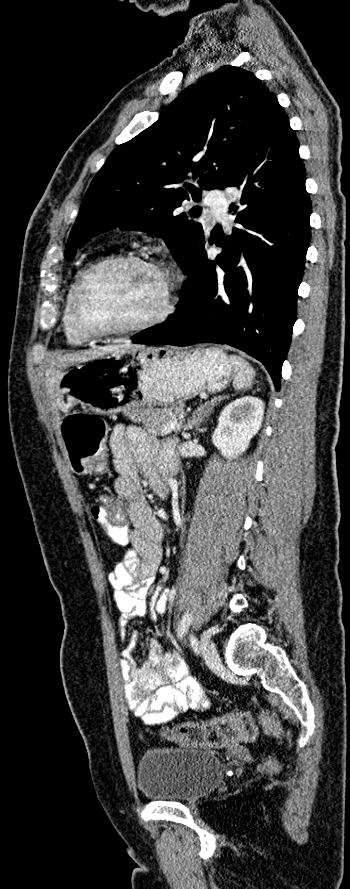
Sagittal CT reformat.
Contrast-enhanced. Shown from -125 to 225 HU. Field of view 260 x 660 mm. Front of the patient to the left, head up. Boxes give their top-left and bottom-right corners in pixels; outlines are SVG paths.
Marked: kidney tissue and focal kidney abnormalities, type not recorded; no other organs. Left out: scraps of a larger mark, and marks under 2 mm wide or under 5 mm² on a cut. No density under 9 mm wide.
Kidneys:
The left renal parenchyma is at x1=210 y1=394 x2=265 y2=458.
No lesion is recorded in the left kidney on this cut.